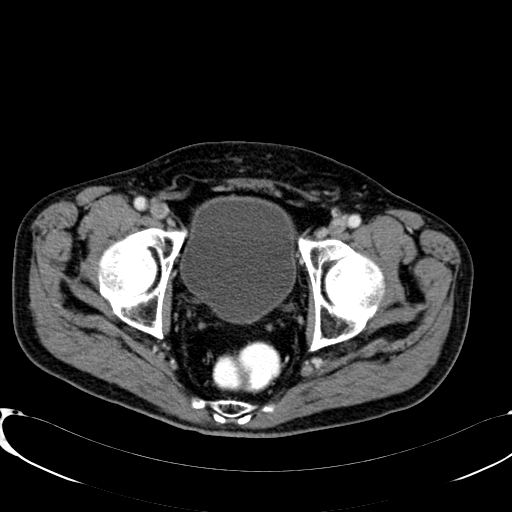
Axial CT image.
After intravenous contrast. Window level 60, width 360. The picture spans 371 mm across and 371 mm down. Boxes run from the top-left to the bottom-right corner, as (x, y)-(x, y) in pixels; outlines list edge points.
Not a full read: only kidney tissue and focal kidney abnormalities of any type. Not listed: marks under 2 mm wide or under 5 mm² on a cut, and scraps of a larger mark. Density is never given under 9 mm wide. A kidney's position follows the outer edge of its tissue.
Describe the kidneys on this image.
No kidney is on this slice, which lies roughly 17 cm below the level of the kidneys.